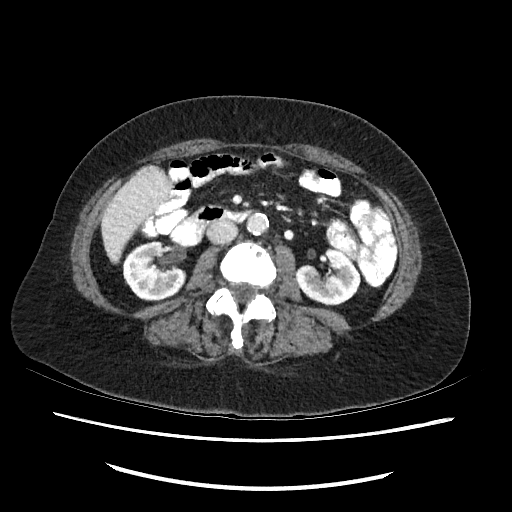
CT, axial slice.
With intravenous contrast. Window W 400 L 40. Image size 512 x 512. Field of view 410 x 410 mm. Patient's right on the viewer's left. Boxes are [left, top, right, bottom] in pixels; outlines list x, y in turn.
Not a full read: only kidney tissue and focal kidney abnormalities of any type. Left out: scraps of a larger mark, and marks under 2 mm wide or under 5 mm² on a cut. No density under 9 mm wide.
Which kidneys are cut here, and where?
Right kidney tissue: outline [151, 242, 161, 242, 160, 244, 162, 256, 154, 257, 149, 263, 151, 265, 155, 266, 162, 273, 165, 273, 171, 269, 180, 269, 185, 273, 185, 280, 181, 288, 171, 296, 159, 300, 140, 298, 133, 292, 132, 288, 126, 281, 123, 274, 123, 265, 129, 254, 135, 249]; the slice crosses its middle third. Left kidney tissue: outline [328, 250, 337, 250, 346, 256, 360, 274, 360, 284, 354, 294, 349, 299, 344, 301, 344, 303, 336, 305, 323, 304, 310, 298, 300, 288, 297, 280, 297, 271, 304, 266, 313, 267, 318, 277, 324, 281, 328, 281, 334, 274, 336, 274, 337, 273, 335, 269, 326, 257, 326, 252].
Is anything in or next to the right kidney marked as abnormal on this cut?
No. No abnormality is recorded in the right kidney on this cut.
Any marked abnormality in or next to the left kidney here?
No. The left kidney shows no marked abnormality here.